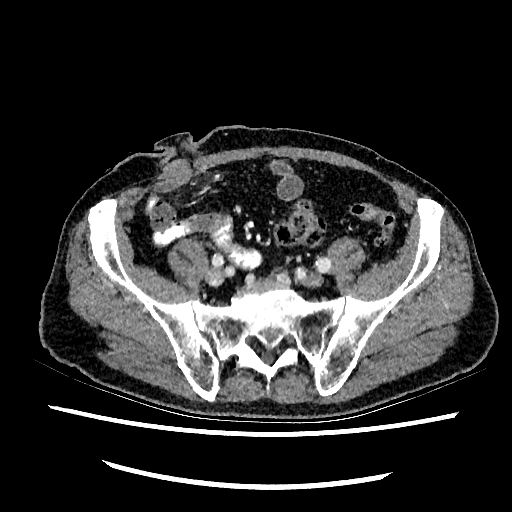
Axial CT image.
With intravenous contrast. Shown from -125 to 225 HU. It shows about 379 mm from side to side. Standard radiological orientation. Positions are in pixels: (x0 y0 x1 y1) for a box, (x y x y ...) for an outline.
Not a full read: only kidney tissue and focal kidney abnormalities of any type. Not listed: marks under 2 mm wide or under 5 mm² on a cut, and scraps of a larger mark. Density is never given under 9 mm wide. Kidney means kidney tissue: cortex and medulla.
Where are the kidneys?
The slice lies below the level of the kidneys, by about 9 cm; no kidney tissue is cut.
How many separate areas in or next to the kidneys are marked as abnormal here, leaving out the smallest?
None.